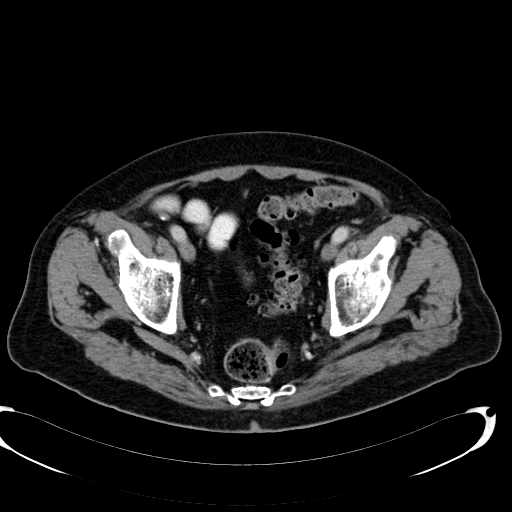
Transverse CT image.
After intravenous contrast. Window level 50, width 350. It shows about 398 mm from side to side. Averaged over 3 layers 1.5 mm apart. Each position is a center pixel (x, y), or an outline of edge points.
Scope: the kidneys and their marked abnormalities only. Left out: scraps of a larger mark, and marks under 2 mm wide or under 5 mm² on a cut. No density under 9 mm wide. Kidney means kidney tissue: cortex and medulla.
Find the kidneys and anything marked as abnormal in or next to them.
This slice is roughly 15 cm below the level of the kidneys and shows no kidney.